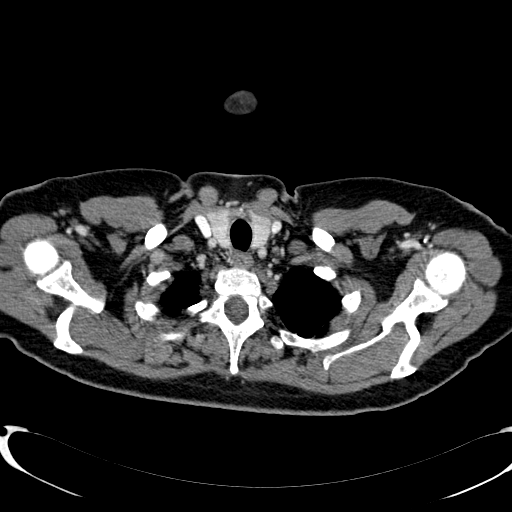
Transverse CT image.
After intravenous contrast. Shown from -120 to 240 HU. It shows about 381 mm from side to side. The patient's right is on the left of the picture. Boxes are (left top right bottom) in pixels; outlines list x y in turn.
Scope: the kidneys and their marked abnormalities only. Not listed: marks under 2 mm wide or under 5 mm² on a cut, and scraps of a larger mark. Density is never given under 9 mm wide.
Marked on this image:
No kidney is on this slice, which lies about 25 cm above the level of the kidneys.